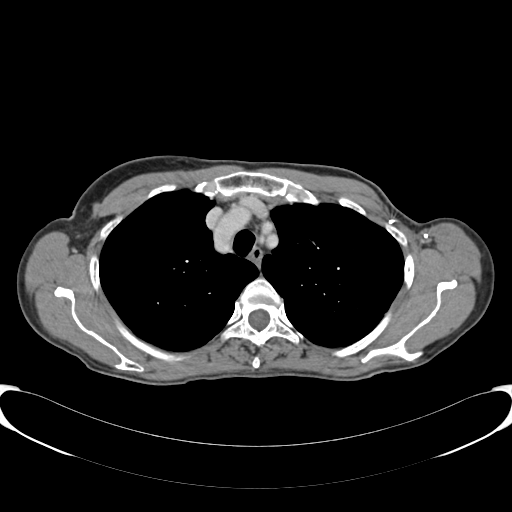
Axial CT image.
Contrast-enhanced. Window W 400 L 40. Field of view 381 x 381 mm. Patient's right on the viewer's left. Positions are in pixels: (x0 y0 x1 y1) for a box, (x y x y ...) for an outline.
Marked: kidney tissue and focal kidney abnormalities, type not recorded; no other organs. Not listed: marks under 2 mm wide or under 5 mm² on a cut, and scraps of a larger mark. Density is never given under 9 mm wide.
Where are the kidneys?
The slice lies above the level of the kidneys, by about 19 cm; no kidney tissue is cut.
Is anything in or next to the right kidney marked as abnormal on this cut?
No.
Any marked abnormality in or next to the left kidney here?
No.